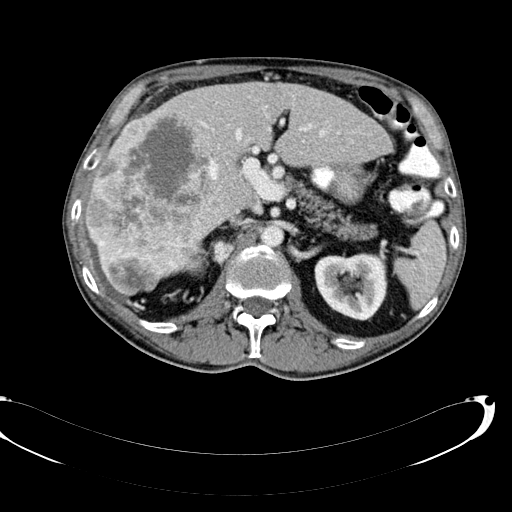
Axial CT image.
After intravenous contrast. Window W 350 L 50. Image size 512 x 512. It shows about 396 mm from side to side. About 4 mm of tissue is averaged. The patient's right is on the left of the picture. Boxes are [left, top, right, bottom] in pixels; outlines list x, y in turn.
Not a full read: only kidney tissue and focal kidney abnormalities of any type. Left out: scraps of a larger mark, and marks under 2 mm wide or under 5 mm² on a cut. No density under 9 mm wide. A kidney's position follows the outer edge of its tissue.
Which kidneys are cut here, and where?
The right kidney is absent. The left renal parenchyma is at [313, 251, 389, 322].
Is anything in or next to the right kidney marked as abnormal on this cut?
No.
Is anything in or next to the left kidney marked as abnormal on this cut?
No. The left kidney shows no marked focal abnormality here.